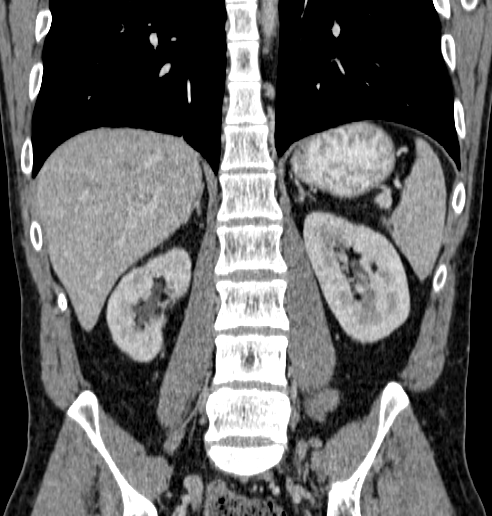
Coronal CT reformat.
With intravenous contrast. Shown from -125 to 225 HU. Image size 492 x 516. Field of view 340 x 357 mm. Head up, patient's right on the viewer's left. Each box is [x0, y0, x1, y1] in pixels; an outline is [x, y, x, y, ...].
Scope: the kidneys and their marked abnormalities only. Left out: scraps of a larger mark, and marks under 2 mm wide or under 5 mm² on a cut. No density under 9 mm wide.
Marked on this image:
The right renal parenchyma is at [105, 247, 193, 364]. Left kidney tissue: [302, 210, 412, 345].
No lesion is recorded in either kidney on this cut.